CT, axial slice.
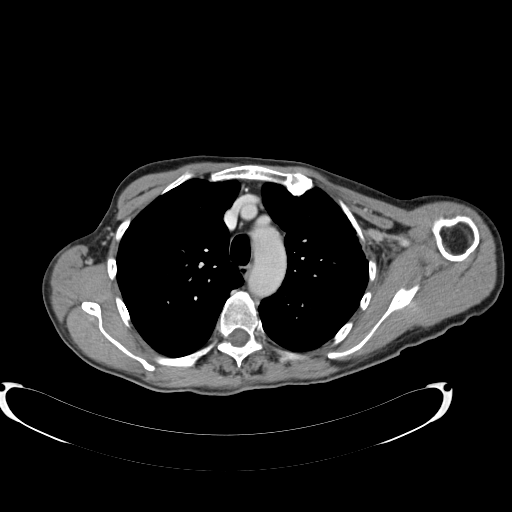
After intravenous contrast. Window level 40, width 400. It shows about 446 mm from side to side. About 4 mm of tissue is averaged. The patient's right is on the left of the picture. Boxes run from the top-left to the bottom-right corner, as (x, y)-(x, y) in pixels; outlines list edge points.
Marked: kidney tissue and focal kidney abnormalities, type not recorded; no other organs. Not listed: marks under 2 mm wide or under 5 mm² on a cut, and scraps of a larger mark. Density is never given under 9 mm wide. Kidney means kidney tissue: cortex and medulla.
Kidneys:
This slice is roughly 22 cm above the level of the kidneys and shows no kidney.